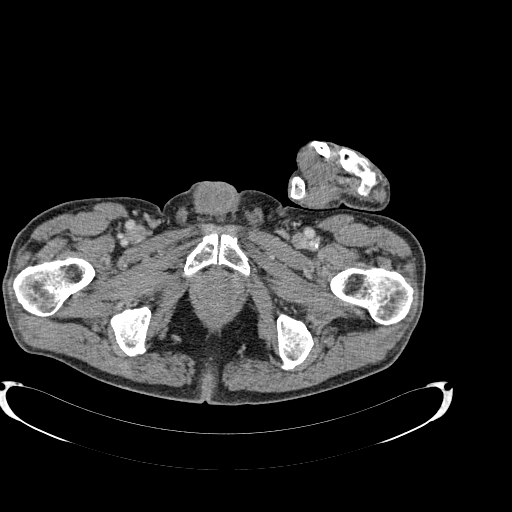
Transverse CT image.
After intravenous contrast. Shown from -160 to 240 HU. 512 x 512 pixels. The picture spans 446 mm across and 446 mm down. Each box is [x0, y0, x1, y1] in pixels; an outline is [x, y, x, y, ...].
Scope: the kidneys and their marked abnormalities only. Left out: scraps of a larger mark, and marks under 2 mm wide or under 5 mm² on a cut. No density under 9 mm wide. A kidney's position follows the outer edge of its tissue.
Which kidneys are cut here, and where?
The slice lies below the level of the kidneys, by about 20 cm; no kidney tissue is cut.
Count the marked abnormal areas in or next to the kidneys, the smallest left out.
None.